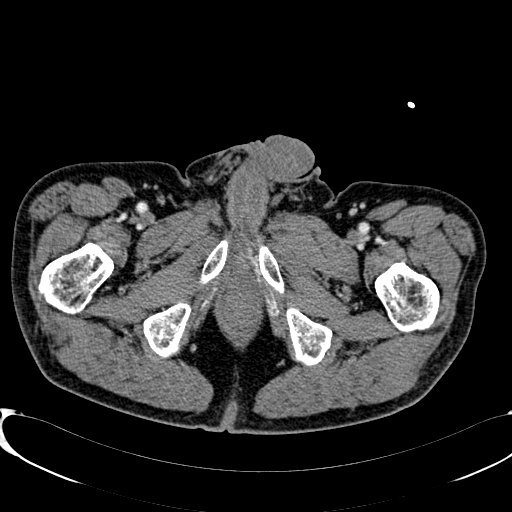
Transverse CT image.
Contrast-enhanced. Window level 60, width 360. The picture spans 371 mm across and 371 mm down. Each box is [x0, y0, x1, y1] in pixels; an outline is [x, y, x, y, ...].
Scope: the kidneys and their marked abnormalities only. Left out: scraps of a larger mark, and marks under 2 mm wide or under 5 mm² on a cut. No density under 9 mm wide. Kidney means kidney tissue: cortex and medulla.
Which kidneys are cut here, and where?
This slice is about 22 cm below the level of the kidneys and shows no kidney.
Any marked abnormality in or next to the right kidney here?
No.
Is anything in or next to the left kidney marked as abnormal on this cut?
No.